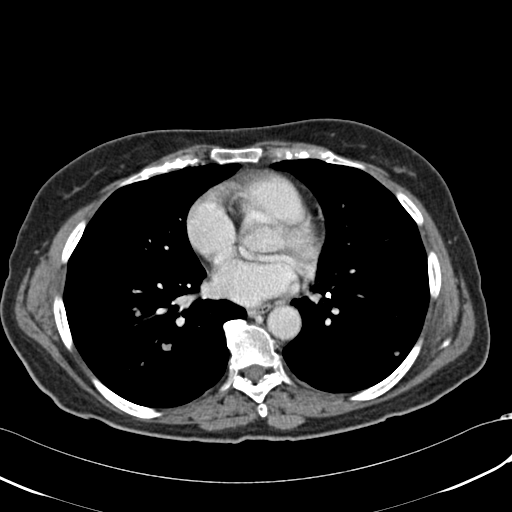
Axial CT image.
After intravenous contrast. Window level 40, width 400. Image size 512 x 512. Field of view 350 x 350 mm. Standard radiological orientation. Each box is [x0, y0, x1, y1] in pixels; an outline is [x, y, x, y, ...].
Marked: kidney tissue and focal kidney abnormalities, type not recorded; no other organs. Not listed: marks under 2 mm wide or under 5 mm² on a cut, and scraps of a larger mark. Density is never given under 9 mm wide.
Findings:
No kidney is on this slice, which lies roughly 12 cm above the level of the kidneys.